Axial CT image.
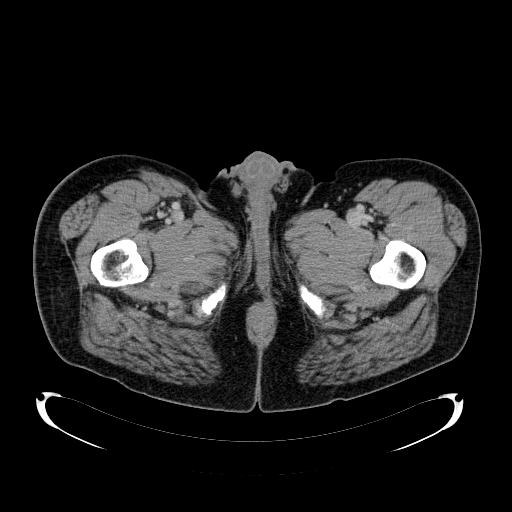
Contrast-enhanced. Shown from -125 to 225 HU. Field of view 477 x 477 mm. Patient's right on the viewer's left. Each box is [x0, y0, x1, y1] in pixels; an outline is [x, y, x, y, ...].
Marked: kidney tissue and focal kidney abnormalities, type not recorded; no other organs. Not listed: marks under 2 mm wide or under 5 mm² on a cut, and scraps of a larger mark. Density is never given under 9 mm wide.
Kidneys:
No kidney is on this slice, which lies about 27 cm below the level of the kidneys.